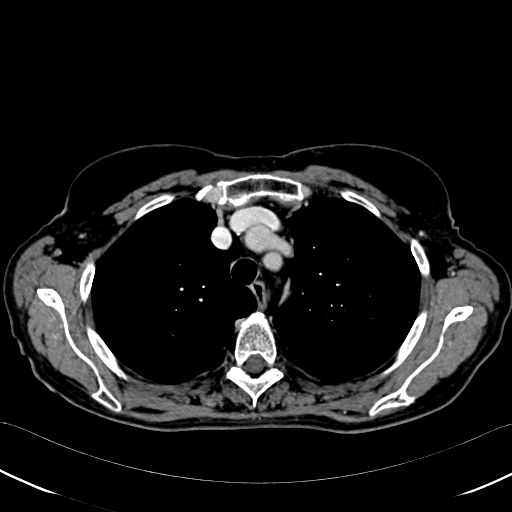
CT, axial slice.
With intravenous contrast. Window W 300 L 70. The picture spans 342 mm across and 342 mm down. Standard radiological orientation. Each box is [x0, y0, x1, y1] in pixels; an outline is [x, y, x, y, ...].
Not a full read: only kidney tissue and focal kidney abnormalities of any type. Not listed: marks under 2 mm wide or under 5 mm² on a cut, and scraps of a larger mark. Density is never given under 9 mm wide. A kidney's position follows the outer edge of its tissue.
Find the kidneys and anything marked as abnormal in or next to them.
This slice is about 21 cm above the level of the kidneys and shows no kidney.